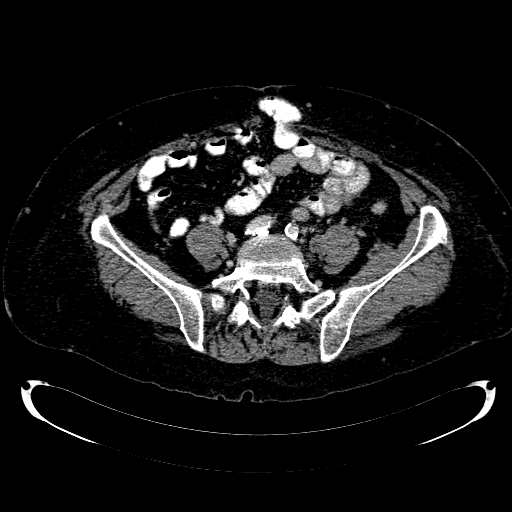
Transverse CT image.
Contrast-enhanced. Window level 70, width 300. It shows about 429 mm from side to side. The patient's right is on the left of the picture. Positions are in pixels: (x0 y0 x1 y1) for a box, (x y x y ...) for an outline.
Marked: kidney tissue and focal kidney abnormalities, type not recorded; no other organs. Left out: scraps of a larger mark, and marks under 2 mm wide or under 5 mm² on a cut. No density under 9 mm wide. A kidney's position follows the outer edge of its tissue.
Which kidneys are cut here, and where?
No kidney is on this slice, which lies roughly 6 cm below the level of the kidney.
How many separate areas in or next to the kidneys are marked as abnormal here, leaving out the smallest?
None.